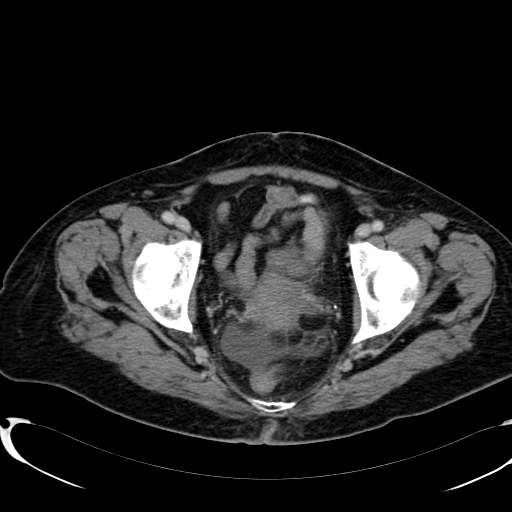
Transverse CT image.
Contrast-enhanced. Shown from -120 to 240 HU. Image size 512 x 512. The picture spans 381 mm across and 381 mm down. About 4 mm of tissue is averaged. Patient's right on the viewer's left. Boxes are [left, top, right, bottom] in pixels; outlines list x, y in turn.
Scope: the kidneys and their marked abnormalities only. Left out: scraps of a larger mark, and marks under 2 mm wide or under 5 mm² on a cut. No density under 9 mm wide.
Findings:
No kidney is on this slice, which lies roughly 14 cm below the level of the kidneys.